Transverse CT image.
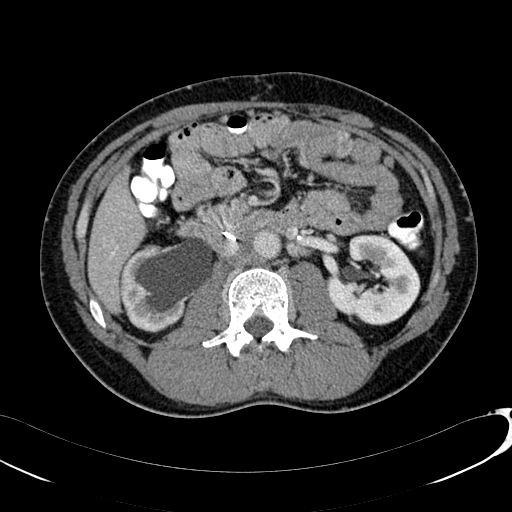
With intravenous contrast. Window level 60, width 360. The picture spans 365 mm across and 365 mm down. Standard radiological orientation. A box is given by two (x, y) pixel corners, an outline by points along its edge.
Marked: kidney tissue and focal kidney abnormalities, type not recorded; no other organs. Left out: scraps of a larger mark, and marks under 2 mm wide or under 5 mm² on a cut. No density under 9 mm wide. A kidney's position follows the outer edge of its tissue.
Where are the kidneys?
Right kidney tissue: outline (147, 248) (156, 249) (159, 252) (154, 258) (148, 259) (148, 260) (151, 260) (140, 270) (138, 275) (139, 284) (143, 290) (150, 296) (151, 303) (158, 308) (168, 308) (175, 301) (181, 301) (184, 306) (184, 313) (182, 317) (174, 325) (159, 331) (148, 331) (137, 327) (128, 316) (122, 298) (123, 270) (135, 255); the slice crosses its middle third. Left kidney tissue: outline (359, 236) (380, 236) (389, 238) (407, 255) (412, 266) (417, 271) (420, 282) (417, 299) (403, 316) (398, 318) (397, 320) (392, 321) (391, 323) (366, 323) (355, 314) (346, 314) (343, 311) (338, 310) (335, 306) (334, 301) (332, 300) (330, 289) (328, 288) (328, 279) (330, 278) (338, 278) (340, 281) (344, 282) (346, 288) (357, 297) (365, 291) (382, 292) (384, 286) (387, 285) (386, 280) (379, 273) (379, 269) (375, 267) (371, 262) (356, 260) (352, 257) (351, 251) (349, 250) (349, 244) (351, 243) (352, 238); the slice crosses its middle third.
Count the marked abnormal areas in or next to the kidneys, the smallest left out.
None.
No abnormality is recorded in either kidney on this cut.